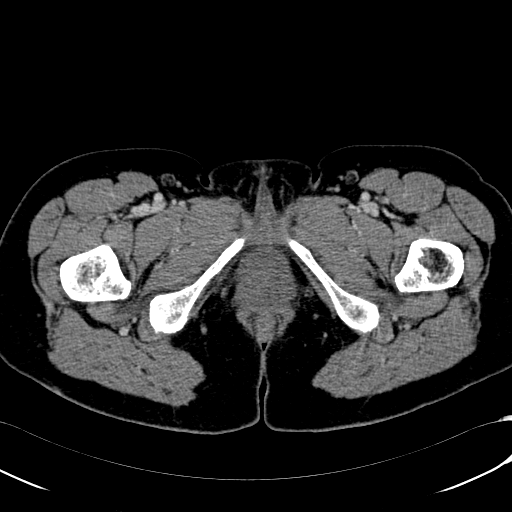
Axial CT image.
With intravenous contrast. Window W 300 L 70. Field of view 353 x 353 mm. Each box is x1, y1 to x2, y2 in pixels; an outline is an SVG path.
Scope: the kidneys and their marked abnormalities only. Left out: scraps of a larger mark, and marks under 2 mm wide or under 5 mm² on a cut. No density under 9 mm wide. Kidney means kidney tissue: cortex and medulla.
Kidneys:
This slice is about 22 cm below the level of the kidneys and shows no kidney.